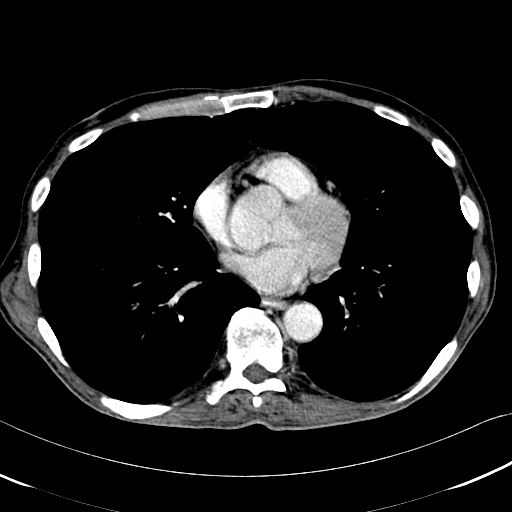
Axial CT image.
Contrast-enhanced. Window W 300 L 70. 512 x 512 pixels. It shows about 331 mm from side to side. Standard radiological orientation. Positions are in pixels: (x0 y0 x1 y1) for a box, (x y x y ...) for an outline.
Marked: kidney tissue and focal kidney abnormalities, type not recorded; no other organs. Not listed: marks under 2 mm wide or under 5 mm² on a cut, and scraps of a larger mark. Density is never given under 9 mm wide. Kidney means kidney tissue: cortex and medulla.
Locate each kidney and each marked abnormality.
No kidney is on this slice, which lies about 7 cm above the level of the kidneys.